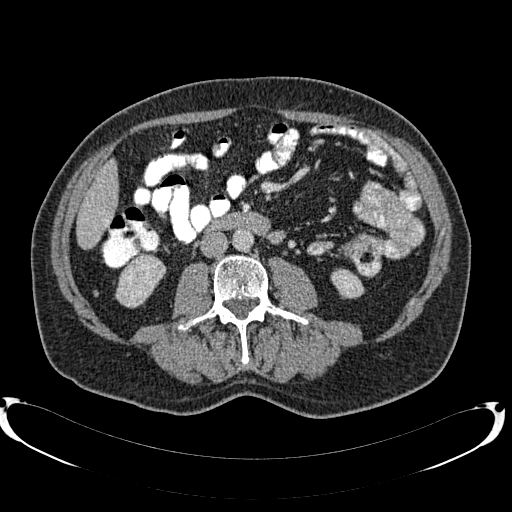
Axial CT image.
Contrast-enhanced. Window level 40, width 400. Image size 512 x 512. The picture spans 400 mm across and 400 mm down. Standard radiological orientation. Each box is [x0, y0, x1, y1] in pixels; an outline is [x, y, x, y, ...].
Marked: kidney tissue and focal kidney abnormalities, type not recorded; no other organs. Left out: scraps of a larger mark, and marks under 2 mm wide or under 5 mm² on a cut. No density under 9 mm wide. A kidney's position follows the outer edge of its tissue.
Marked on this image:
Right kidney [116, 253, 167, 309]; the slice crosses its lower third. Left kidney tissue: [330, 268, 366, 300], cut through its lower third.
No abnormality is recorded in either kidney on this cut.